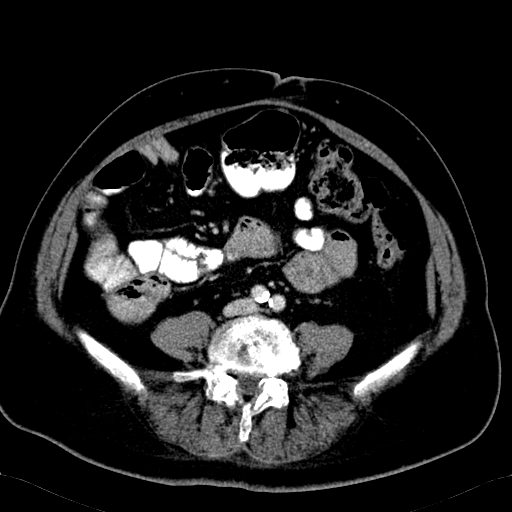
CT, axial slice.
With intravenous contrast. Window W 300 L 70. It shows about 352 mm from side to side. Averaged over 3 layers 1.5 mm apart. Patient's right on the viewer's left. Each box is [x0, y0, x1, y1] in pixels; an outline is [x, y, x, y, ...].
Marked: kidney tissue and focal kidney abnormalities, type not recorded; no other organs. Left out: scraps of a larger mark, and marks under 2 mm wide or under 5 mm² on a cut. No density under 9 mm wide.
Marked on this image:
No kidney is on this slice, which lies less than 3 cm below the level of the kidney.